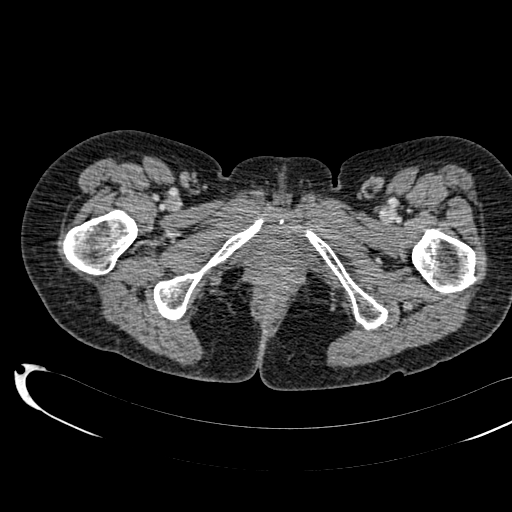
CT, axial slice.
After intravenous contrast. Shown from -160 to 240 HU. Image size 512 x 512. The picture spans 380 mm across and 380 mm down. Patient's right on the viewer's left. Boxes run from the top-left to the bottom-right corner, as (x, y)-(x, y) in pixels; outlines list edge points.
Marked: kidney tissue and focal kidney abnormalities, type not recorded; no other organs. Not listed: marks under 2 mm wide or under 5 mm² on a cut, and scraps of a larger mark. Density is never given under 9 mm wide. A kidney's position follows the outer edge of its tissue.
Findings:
This slice is about 25 cm below the level of the kidneys and shows no kidney.